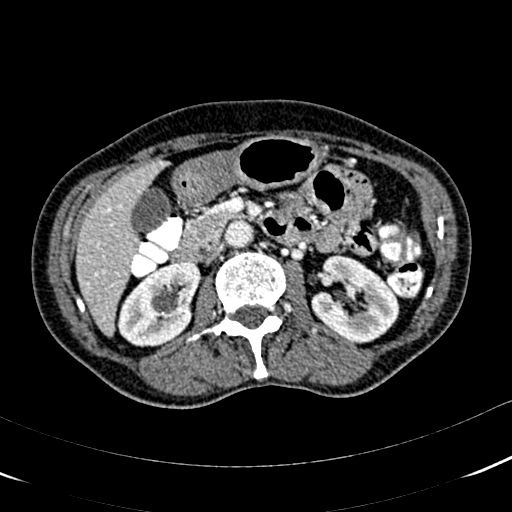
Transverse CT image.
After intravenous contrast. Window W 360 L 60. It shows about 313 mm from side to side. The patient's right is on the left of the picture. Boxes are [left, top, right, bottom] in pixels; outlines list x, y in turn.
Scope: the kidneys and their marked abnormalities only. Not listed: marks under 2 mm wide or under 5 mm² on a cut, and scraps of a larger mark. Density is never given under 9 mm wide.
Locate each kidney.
Right kidney tissue: outline [182, 262, 192, 263, 196, 266, 199, 269, 201, 277, 198, 287, 190, 300, 190, 321, 180, 334, 168, 342, 164, 342, 158, 345, 132, 344, 120, 333, 119, 329, 120, 311, 126, 299, 129, 297, 129, 294, 152, 273, 160, 270, 163, 267]. Left kidney tissue: outline [335, 255, 342, 255, 343, 257, 353, 258, 354, 260, 357, 260, 358, 262, 365, 265, 371, 272, 380, 276, 381, 279, 384, 281, 386, 287, 391, 291, 391, 293, 396, 298, 398, 302, 398, 314, 396, 321, 394, 322, 393, 326, 390, 327, 378, 339, 371, 340, 370, 342, 363, 342, 362, 344, 353, 342, 352, 340, 348, 340, 339, 332, 324, 324, 314, 312, 314, 309, 312, 308, 312, 298, 319, 293, 330, 294, 332, 298, 340, 304, 340, 307, 344, 309, 349, 316, 356, 316, 358, 312, 362, 311, 363, 304, 365, 303, 365, 295, 357, 287, 354, 287, 349, 283, 346, 283, 345, 280, 333, 278, 327, 273, 324, 268, 324, 263, 330, 257, 334, 257].
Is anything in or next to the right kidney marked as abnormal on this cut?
Yes. Lesion of the right kidney, 17 x 16 mm, at [150, 288, 180, 316]; mean about 15 HU, darker than the nearby kidney tissue (about 165 HU).
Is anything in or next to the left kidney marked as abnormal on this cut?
No. The left kidney shows no marked lesion here.